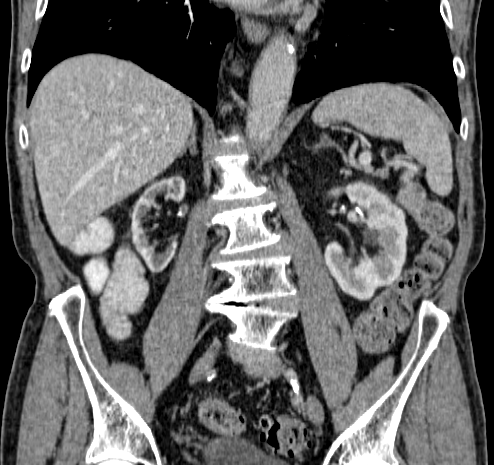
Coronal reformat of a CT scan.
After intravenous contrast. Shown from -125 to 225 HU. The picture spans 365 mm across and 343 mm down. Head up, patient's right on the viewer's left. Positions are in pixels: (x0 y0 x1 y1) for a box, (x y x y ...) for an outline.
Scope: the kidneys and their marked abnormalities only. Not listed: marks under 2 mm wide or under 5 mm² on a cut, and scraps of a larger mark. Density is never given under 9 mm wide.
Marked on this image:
Right kidney tissue: outline (167 177 182 177 184 179 185 196 181 201 174 201 170 197 171 194 165 190 163 191 160 195 156 195 153 198 151 205 146 212 145 225 151 238 154 252 156 254 160 254 163 252 172 242 177 242 177 250 172 259 172 262 165 270 161 272 153 272 147 266 147 263 138 252 135 246 134 235 132 230 132 215 136 208 136 202 140 200 144 191 155 181 160 181). Left kidney tissue: outline (358 181 364 181 370 185 373 185 382 193 385 193 391 199 392 202 403 211 404 220 408 228 408 237 406 239 406 260 403 265 402 274 396 282 388 286 382 286 377 289 372 298 366 301 355 299 351 295 347 295 338 286 325 260 326 246 329 242 337 242 341 246 345 256 350 260 354 266 355 266 361 260 367 260 369 258 372 258 381 249 379 243 376 240 375 233 368 228 367 223 365 221 367 218 367 215 360 209 358 205 353 205 345 193 346 185 350 185).
No focal lesion is recorded in either kidney on this cut.